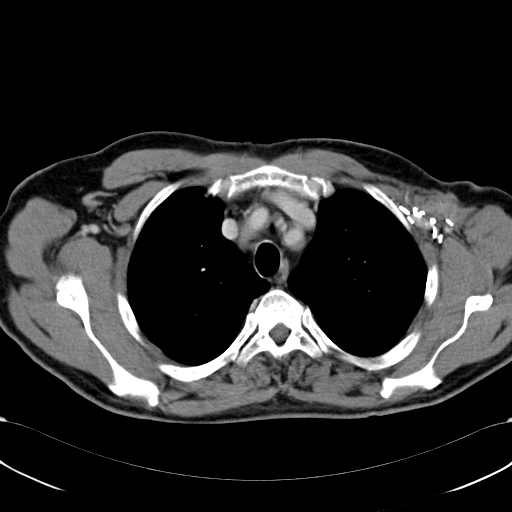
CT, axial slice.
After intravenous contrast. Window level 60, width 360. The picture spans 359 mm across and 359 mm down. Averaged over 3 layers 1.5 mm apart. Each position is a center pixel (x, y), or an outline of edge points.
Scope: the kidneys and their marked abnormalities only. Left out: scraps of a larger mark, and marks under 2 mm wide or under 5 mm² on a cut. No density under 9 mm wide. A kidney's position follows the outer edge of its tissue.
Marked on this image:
No kidney is on this slice, which lies about 24 cm above the level of the kidneys.